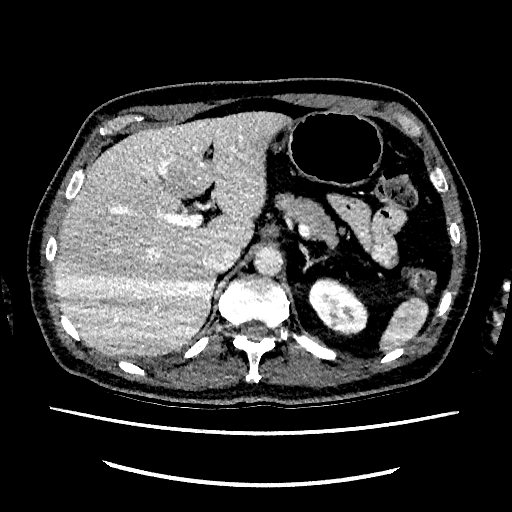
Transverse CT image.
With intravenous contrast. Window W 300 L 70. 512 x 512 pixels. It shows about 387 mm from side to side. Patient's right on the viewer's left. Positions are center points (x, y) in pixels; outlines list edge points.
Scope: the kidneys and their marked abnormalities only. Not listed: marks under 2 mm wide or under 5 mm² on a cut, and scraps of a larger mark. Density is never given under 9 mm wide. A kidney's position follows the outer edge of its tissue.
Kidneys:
The right kidney is not seen on this cut. Left kidney tissue: outline (321, 280) (333, 280) (334, 282) (341, 284) (342, 286) (347, 288) (349, 292) (351, 292) (358, 299) (361, 300) (361, 302) (364, 304) (366, 308) (366, 311) (368, 312) (368, 315) (366, 316) (365, 327) (361, 331) (355, 333) (344, 333) (335, 331) (334, 329) (328, 327) (320, 319) (318, 313) (312, 307) (310, 302) (310, 292) (312, 287) (315, 286), cut through its upper third.
No focal abnormality is marked in the left kidney on this image.